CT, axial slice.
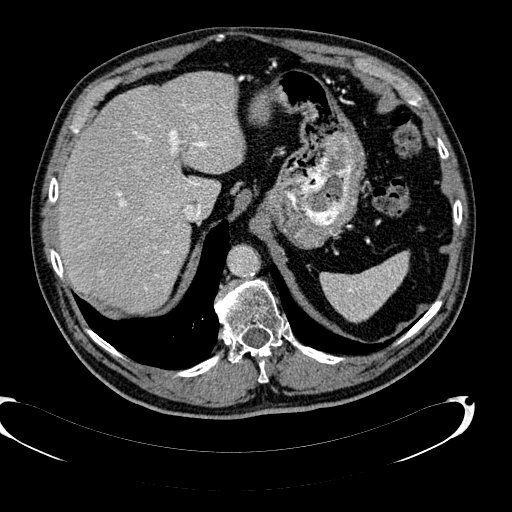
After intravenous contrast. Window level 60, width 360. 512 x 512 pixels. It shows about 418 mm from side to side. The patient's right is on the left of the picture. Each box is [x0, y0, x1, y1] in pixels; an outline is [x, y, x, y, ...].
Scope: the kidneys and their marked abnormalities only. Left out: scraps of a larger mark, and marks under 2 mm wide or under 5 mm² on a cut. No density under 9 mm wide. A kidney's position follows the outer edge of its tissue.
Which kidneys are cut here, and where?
No kidney is on this slice, which lies about 4 cm above the level of the kidneys.
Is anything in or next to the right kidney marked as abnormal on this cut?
No.
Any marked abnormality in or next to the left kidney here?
No.